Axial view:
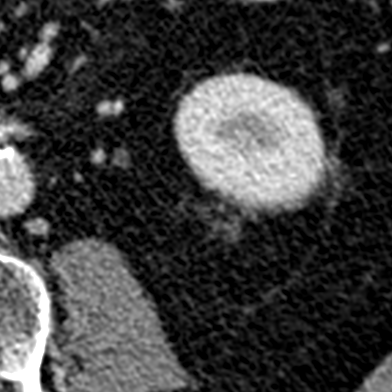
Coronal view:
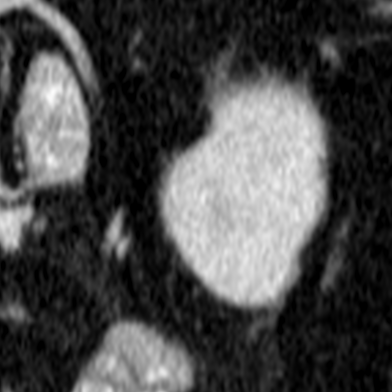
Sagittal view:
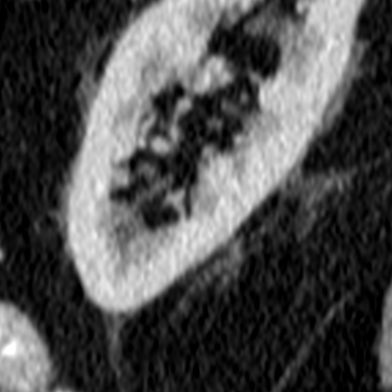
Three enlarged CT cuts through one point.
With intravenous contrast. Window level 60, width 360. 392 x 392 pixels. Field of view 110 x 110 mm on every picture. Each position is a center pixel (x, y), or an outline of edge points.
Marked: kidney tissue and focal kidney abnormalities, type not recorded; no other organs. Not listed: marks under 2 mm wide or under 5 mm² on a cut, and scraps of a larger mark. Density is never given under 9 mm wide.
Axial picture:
Left kidney tissue: outline (225, 76) (246, 76) (276, 84) (288, 94) (309, 106) (315, 116) (315, 134) (323, 153) (323, 176) (305, 199) (297, 199) (284, 204) (249, 204) (236, 199) (225, 199) (192, 166) (178, 135) (178, 117) (183, 104) (206, 81); the slice crosses its lower pole.
No focal abnormality is marked in the left kidney on this image.
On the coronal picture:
Left kidney tissue: outline (253, 93) (288, 94) (304, 107) (305, 112) (321, 128) (314, 150) (314, 165) (317, 170) (317, 204) (312, 214) (311, 223) (306, 231) (305, 242) (293, 262) (287, 289) (270, 300) (261, 303) (248, 303) (239, 300) (205, 282) (178, 242) (176, 230) (164, 209) (170, 170) (180, 160) (199, 149) (203, 138) (211, 128) (214, 107) (230, 94).
No focal abnormality is marked in the left kidney on this image.
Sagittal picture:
Left kidney tissue: outline (162, 0) (242, 0) (225, 14) (208, 36) (197, 69) (174, 78) (141, 113) (131, 137) (130, 162) (127, 173) (114, 193) (114, 197) (121, 210) (114, 225) (113, 235) (126, 240) (131, 238) (156, 238) (163, 233) (190, 209) (202, 170) (210, 161) (221, 157) (248, 139) (259, 118) (259, 112) (264, 103) (280, 53) (299, 18) (304, 1) (362, 0) (362, 3) (355, 22) (355, 38) (347, 54) (347, 74) (328, 92) (315, 124) (290, 172) (245, 215) (224, 243) (192, 269) (184, 271) (147, 301) (124, 312) (112, 313) (105, 310) (79, 275) (67, 232) (67, 206) (76, 169) (86, 142) (90, 105) (100, 86) (102, 73) (122, 37) (147, 9) (cut off by the picture's edge).
No focal abnormality is recorded in the left kidney on this cut.